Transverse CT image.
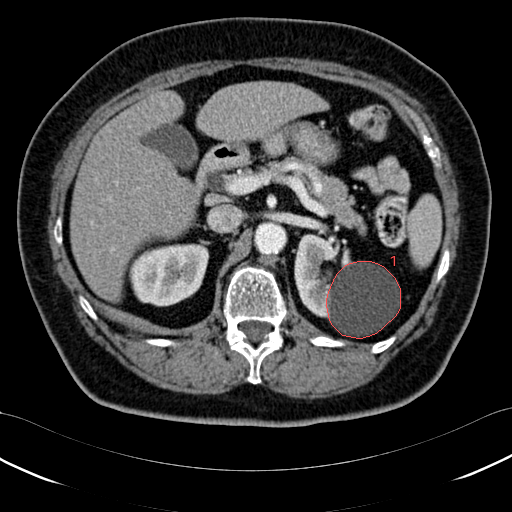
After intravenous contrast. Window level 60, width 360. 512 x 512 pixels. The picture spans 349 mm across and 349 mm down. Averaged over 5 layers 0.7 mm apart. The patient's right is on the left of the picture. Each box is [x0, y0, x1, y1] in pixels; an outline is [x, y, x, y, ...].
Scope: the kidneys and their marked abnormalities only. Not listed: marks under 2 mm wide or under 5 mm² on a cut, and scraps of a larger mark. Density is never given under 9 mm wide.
Right kidney tissue: [130, 243, 211, 309], cut through its upper pole. Left kidney tissue: outline [305, 235, 319, 236, 322, 239, 328, 241, 333, 247, 334, 257, 338, 257, 342, 254, 352, 254, 351, 257, 354, 264, 343, 269, 340, 264, 342, 263, 340, 263, 343, 261, 339, 260, 342, 258, 339, 257, 327, 259, 320, 263, 323, 264, 321, 266, 321, 271, 323, 273, 322, 279, 324, 283, 326, 285, 327, 285, 330, 282, 334, 283, 328, 299, 328, 307, 330, 313, 330, 317, 328, 318, 318, 316, 309, 310, 302, 301, 299, 295, 299, 291, 296, 287, 294, 262, 299, 242].
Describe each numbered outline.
1. The left kidney has a focal lesion of 53 x 48 mm, mean about 5 HU, close to water in density.